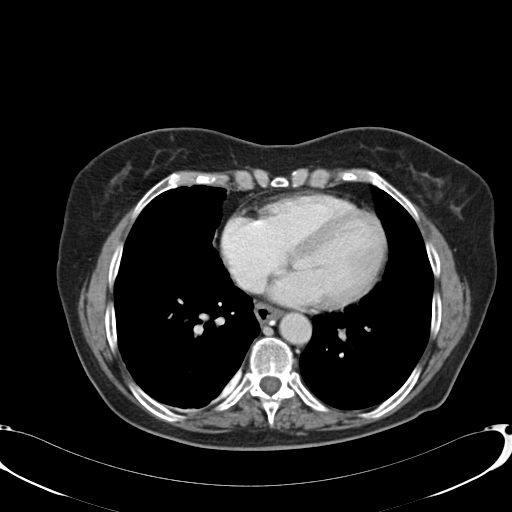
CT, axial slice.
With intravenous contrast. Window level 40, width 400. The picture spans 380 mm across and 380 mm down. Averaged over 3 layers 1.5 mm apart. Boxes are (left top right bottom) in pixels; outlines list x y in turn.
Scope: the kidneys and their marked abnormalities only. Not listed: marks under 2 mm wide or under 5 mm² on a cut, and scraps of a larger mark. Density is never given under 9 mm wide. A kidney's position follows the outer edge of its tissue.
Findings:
This slice is about 9 cm above the level of the kidneys and shows no kidney.